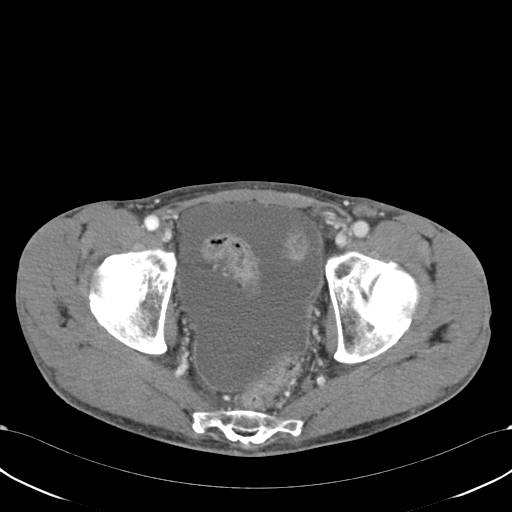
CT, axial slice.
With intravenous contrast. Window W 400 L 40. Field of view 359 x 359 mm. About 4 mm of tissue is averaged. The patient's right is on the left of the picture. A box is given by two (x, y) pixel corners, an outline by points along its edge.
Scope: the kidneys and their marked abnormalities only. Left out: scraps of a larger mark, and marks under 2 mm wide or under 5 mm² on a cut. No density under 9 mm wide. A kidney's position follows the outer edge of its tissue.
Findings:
The slice lies below the level of the kidney, by roughly 13 cm; no kidney tissue is cut.